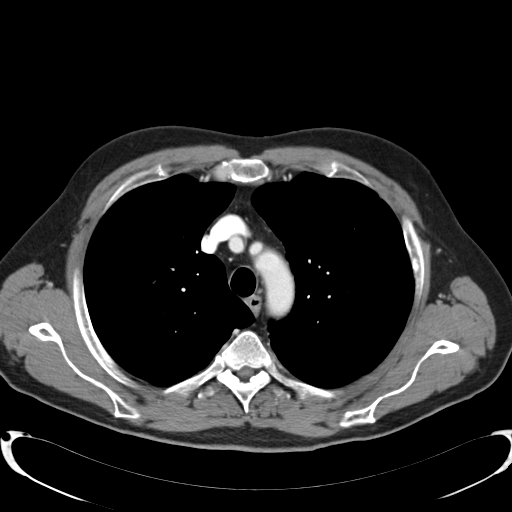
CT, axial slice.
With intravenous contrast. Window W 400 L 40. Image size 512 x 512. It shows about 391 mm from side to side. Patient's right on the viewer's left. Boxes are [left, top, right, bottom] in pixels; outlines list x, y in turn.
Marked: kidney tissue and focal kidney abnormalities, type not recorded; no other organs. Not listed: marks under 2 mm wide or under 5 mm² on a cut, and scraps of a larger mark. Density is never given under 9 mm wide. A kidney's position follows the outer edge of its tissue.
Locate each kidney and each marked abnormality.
This slice is about 24 cm above the level of the kidney and shows no kidney.